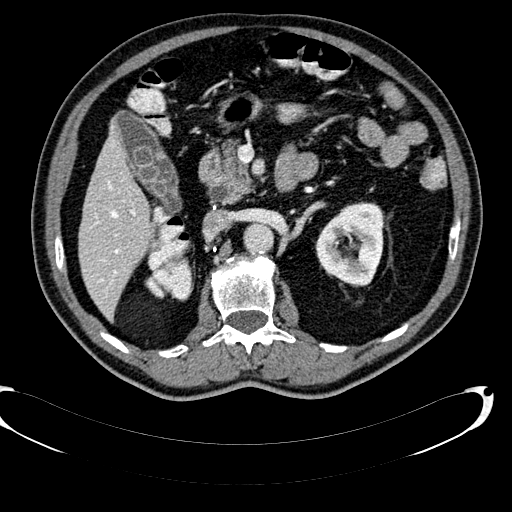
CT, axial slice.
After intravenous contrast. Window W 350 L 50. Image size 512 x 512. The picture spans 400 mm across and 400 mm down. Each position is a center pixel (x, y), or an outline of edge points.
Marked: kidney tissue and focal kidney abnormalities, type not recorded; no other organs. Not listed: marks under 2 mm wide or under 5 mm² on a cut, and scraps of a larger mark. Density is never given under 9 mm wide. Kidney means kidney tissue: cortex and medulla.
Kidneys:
The right kidney is absent. Left kidney tissue: outline (355, 204) (374, 204) (379, 206) (379, 208) (383, 212) (383, 252) (381, 253) (381, 259) (378, 268) (376, 269) (371, 282) (366, 285) (349, 284) (343, 282) (336, 276) (329, 274) (321, 265) (316, 250) (317, 239) (319, 238) (321, 232) (323, 231) (326, 225) (334, 218) (336, 218) (344, 207), at the level of its upper pole.
The left kidney shows no marked focal lesion here.